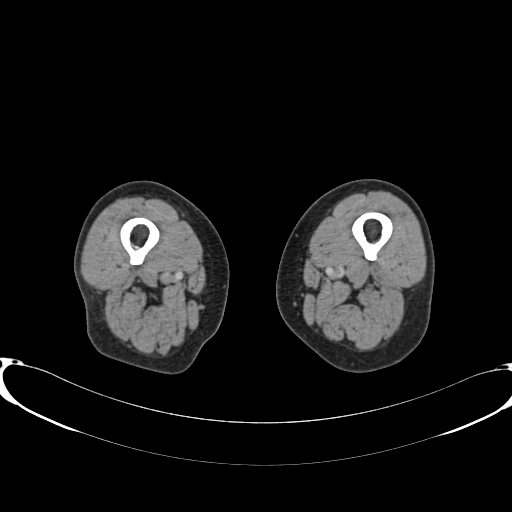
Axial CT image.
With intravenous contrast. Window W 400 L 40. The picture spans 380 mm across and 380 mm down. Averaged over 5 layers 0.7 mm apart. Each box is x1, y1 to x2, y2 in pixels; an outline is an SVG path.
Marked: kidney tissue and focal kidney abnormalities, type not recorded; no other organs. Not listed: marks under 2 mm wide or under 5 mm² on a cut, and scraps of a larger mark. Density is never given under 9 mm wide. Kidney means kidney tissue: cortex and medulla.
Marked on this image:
This slice is roughly 40 cm below the level of the kidneys and shows no kidney.